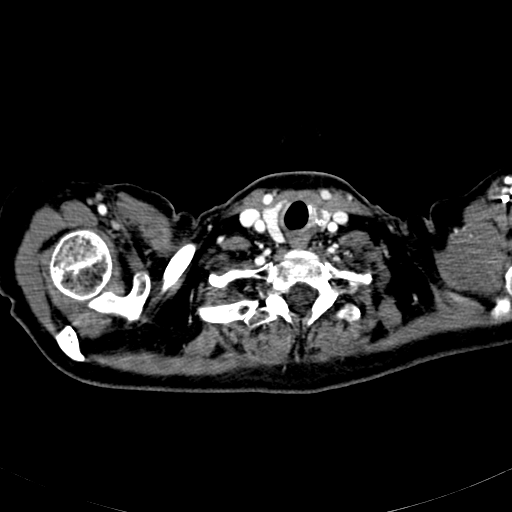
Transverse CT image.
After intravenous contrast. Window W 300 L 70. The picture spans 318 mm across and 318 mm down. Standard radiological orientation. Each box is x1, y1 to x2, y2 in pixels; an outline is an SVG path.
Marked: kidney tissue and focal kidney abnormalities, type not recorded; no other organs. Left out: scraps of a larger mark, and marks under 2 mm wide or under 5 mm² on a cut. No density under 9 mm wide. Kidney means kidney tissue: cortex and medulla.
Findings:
No kidney is on this slice, which lies about 25 cm above the level of the kidneys.